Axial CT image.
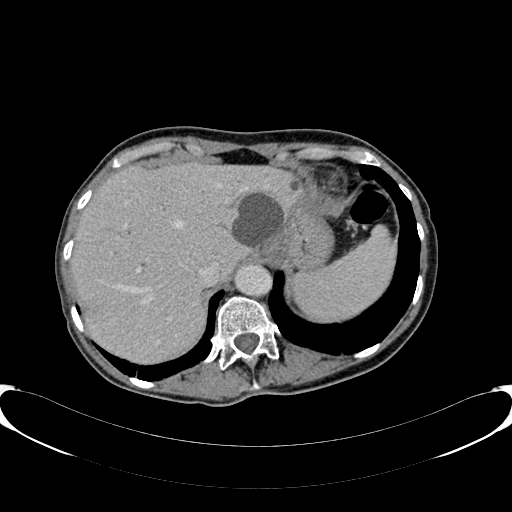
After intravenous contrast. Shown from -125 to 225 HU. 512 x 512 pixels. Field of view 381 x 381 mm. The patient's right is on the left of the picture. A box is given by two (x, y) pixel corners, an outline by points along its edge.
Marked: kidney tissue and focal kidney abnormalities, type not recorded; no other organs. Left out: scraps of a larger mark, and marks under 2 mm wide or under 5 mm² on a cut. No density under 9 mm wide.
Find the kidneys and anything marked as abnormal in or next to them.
The slice lies above the level of the kidneys, by less than 3 cm; no kidney tissue is cut.